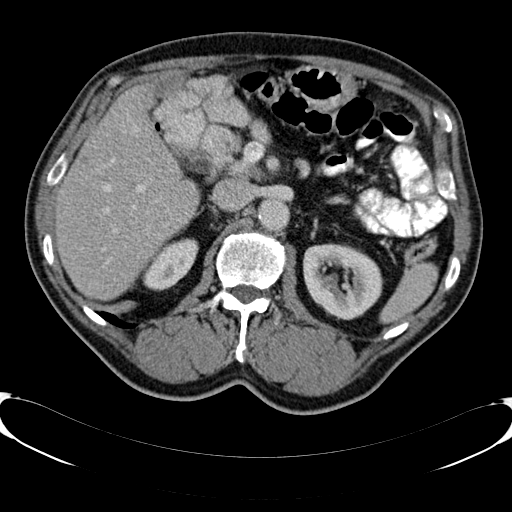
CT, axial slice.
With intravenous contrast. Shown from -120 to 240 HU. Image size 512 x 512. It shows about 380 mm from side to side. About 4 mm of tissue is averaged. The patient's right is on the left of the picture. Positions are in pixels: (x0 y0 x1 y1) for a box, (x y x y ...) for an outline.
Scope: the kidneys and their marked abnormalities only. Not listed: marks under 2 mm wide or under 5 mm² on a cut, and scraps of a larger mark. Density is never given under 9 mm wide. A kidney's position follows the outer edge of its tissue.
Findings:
The right renal parenchyma is at (141 237 199 291), cut through its upper pole. Left kidney tissue: (301 243 382 321); the slice crosses its upper pole.
No focal abnormality is marked in either kidney on this image.